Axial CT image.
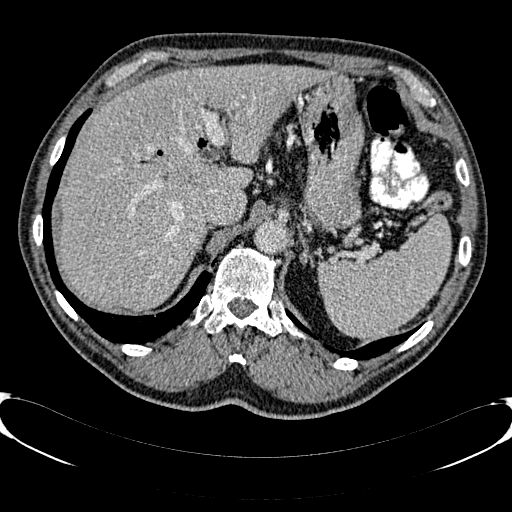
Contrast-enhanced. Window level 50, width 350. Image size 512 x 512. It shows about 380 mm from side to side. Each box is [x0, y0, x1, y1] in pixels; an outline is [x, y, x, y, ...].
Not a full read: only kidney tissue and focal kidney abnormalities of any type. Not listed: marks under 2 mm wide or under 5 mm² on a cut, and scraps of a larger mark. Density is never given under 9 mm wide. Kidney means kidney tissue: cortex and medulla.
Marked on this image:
The slice lies above the level of the kidneys, by less than 3 cm; no kidney tissue is cut.